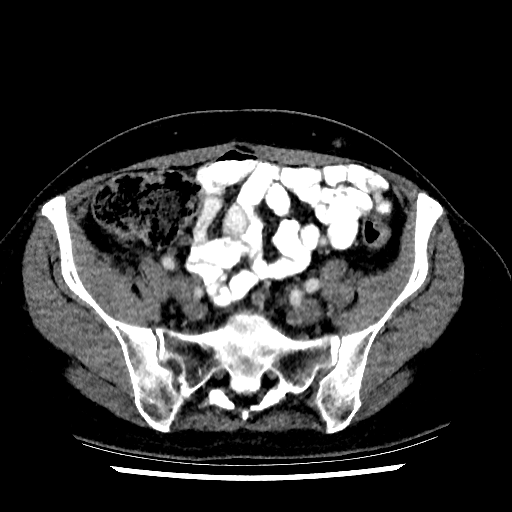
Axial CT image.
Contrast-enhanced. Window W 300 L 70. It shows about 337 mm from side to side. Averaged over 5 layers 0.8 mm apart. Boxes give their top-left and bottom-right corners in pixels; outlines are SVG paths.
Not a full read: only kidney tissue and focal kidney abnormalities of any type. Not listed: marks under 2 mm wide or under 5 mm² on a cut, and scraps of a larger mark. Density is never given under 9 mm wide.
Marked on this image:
No kidney is on this slice, which lies about 8 cm below the level of the kidneys.